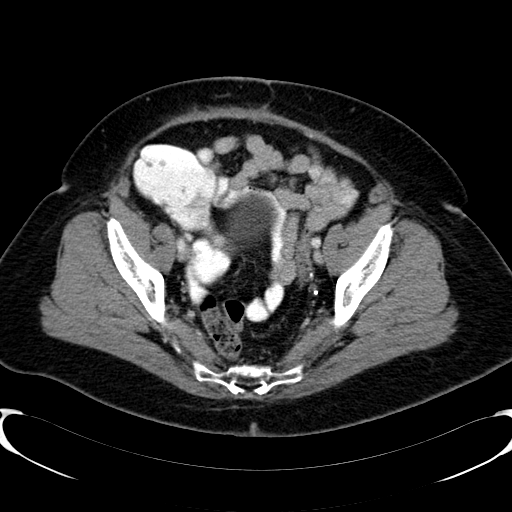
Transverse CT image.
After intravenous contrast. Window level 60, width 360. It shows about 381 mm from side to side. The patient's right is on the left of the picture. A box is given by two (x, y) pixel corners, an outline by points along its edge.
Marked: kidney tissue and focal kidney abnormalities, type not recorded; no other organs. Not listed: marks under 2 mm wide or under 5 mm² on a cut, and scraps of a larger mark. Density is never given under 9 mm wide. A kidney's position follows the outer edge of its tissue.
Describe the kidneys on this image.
The slice lies below the level of the kidneys, by about 11 cm; no kidney tissue is cut.